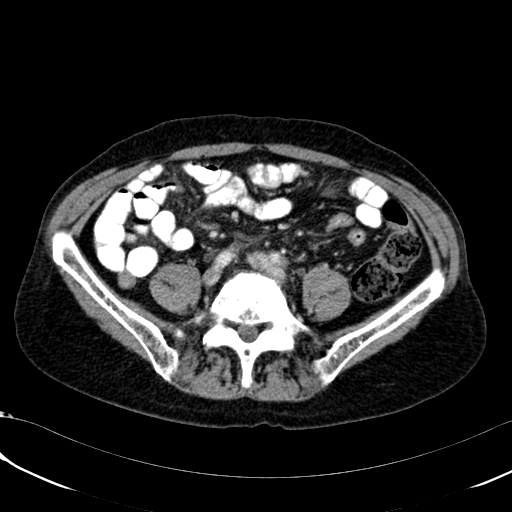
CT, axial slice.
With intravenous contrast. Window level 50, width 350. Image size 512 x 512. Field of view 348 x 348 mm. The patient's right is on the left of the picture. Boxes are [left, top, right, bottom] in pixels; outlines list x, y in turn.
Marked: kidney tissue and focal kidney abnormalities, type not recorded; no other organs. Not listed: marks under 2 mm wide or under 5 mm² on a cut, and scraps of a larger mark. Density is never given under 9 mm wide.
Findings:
This slice is about 3 cm below the level of the kidneys and shows no kidney.